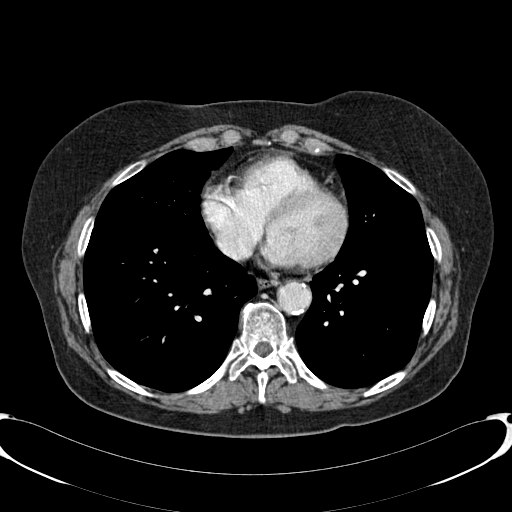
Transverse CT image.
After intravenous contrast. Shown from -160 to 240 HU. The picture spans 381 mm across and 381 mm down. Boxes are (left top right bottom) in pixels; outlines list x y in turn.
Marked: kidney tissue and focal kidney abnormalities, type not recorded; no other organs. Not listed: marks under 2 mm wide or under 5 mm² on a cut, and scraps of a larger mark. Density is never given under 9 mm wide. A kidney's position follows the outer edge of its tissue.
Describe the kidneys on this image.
This slice is about 8 cm above the level of the kidney and shows no kidney.